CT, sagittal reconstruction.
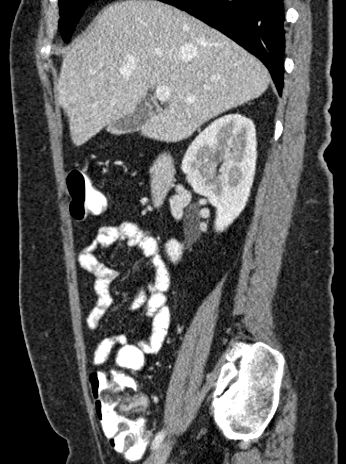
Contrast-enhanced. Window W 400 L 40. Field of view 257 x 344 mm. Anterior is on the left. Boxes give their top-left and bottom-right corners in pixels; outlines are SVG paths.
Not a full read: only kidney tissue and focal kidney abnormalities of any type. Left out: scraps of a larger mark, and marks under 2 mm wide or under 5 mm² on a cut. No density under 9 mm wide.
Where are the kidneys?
Right kidney tissue: in two parts, outline M171 237H174L181 242V251L183 253V257L181 260V263L179 265H172L165 256L164 244Z and outline M230 114L241 115L251 119L253 122L256 128V147L258 150L256 157L257 165L253 185L249 192L243 211L232 225L229 226L222 233H215L213 230L216 224V220L215 208L213 204L210 200L205 199L191 188L188 184L185 174L180 168L187 148L201 131L213 121Z.
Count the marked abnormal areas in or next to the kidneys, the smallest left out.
None.
No focal abnormality is recorded in the right kidney on this cut.